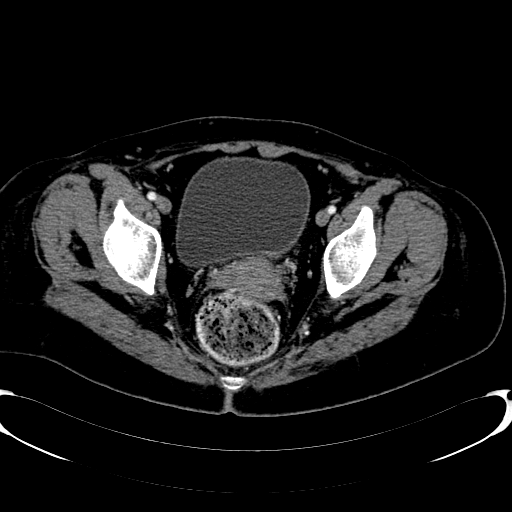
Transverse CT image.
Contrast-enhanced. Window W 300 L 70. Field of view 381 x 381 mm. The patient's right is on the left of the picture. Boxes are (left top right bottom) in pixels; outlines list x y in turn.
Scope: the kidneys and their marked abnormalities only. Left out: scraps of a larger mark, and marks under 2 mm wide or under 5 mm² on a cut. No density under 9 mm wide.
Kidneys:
This slice is roughly 14 cm below the level of the kidneys and shows no kidney.